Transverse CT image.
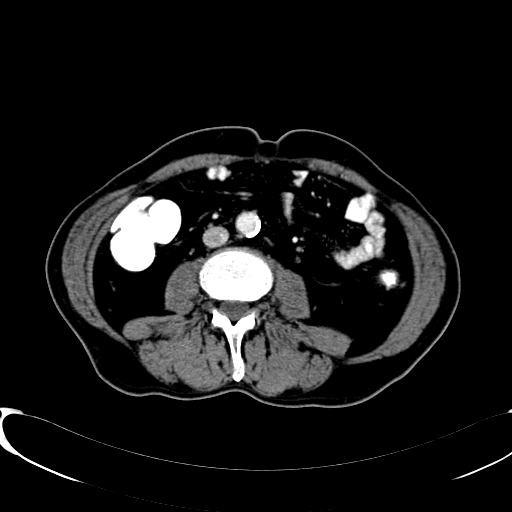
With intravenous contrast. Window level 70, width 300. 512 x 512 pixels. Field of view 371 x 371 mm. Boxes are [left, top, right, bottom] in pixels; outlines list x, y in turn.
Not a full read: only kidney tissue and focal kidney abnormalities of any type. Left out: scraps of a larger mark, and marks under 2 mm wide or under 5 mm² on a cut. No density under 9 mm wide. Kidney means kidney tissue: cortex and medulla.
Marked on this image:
No kidney is on this slice, which lies less than 3 cm below the level of the kidneys.